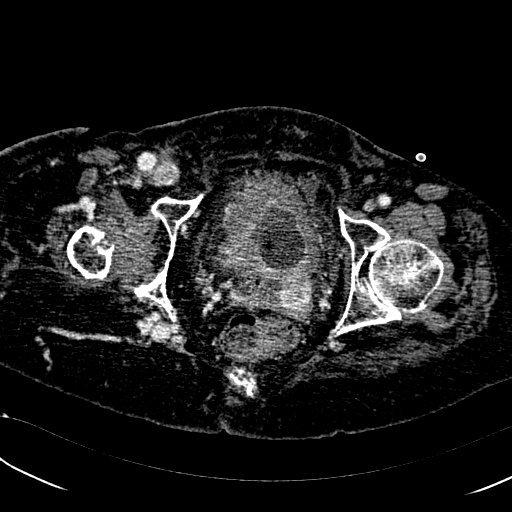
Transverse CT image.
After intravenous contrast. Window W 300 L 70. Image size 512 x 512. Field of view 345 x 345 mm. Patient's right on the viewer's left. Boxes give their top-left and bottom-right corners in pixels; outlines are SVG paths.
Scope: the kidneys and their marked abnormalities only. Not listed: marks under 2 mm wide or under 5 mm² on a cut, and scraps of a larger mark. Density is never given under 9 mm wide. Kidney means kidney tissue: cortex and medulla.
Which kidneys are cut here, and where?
The slice lies below the level of the kidney, by roughly 18 cm; no kidney tissue is cut.
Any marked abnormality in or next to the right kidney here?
No.
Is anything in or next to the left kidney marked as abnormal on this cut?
No.